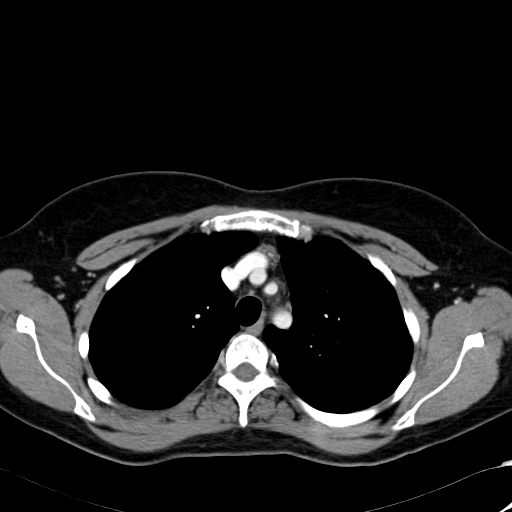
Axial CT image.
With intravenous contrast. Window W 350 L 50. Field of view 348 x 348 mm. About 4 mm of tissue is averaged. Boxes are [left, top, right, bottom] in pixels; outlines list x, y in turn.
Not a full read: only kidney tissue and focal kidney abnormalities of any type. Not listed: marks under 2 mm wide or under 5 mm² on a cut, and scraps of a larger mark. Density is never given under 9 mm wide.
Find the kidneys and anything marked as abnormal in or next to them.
No kidney is on this slice, which lies roughly 19 cm above the level of the kidneys.